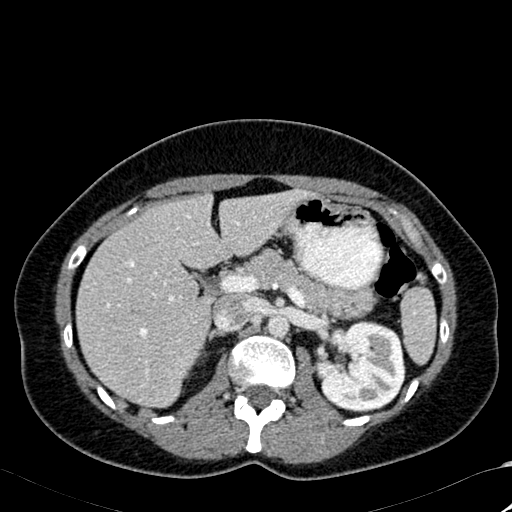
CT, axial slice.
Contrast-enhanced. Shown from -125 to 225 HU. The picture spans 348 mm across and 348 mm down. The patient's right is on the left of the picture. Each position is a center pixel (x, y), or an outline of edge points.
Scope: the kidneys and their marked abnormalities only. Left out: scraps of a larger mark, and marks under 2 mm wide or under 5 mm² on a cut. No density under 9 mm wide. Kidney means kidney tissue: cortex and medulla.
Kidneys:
The right kidney ends at about this level. Left kidney tissue: outline (356, 323) (373, 323) (386, 327) (396, 333) (400, 338) (404, 367) (404, 378) (402, 386) (394, 399) (388, 405) (381, 408) (370, 410) (347, 410) (329, 401) (324, 394) (324, 379) (319, 373) (319, 367) (326, 362) (333, 365) (339, 374) (343, 374) (348, 371) (348, 365) (350, 362) (350, 358) (346, 353) (338, 349) (332, 340) (332, 335) (340, 330) (346, 332) (349, 327), at the level of its interpolar region.
No abnormality is recorded in the left kidney on this cut.